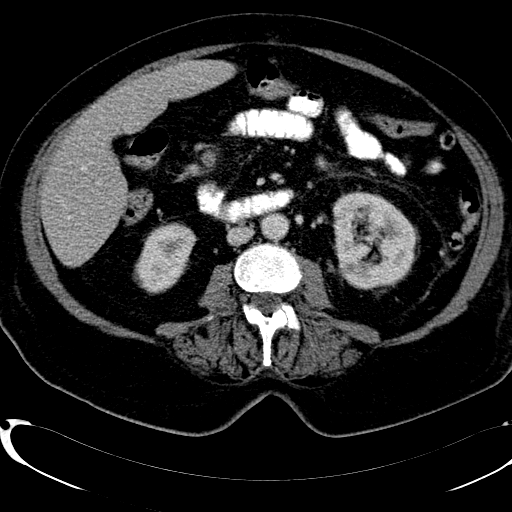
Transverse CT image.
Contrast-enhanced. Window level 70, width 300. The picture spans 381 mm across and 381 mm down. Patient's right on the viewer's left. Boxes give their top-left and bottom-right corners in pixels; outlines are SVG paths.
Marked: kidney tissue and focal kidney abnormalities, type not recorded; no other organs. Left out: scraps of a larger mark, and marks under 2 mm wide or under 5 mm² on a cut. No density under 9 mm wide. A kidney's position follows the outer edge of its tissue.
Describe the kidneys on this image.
The right renal parenchyma is at x1=134 y1=222 x2=198 y2=295; the slice crosses its lower pole. Left kidney x1=331 y1=190 x2=419 y2=291.
Focal lesion of the left kidney, at x1=345 y1=263 x2=354 y2=273; seen only at its margin on this cut.